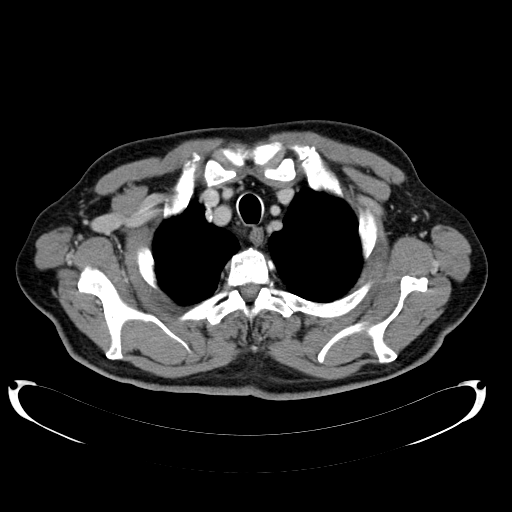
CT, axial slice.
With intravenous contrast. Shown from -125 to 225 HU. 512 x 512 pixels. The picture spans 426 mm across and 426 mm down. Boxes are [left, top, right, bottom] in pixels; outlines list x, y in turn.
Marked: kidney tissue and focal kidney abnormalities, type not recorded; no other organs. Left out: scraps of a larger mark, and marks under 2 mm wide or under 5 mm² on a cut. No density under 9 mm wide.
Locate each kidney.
No kidney is on this slice, which lies roughly 24 cm above the level of the kidneys.
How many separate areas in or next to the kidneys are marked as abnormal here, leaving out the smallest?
None.